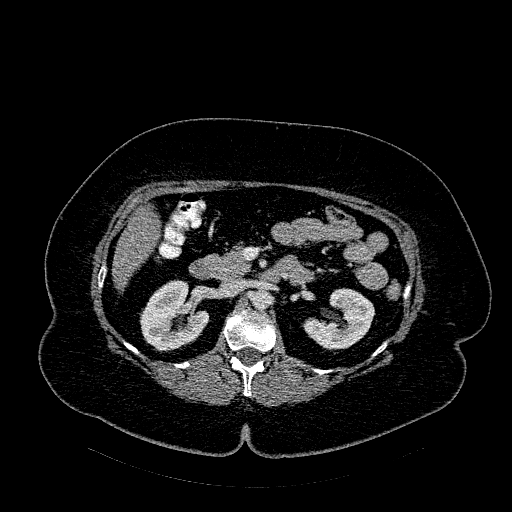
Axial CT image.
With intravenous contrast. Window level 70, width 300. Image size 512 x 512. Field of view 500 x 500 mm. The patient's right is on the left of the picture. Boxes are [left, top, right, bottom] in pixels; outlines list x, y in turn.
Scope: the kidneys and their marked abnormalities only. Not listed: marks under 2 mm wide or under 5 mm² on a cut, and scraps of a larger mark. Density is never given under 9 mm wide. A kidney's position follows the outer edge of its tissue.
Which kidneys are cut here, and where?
Right kidney [139, 280, 211, 351], at the level of its mid portion. The left renal parenchyma is at [303, 287, 377, 351]; the slice crosses its mid portion.
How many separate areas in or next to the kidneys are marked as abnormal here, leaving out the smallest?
None.
No focal abnormality is marked in either kidney on this image.